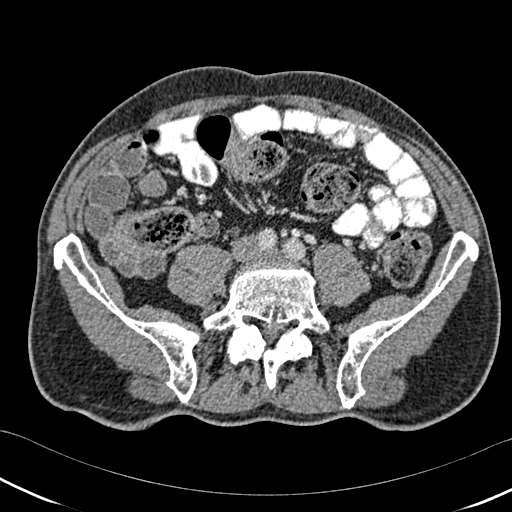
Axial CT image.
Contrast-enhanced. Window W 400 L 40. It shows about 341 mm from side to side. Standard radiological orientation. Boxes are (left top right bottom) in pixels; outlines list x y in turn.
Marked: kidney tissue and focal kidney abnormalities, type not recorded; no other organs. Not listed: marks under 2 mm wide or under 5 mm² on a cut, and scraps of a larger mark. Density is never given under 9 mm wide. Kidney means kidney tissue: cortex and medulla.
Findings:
The slice lies below the level of the kidneys, by roughly 6 cm; no kidney tissue is cut.